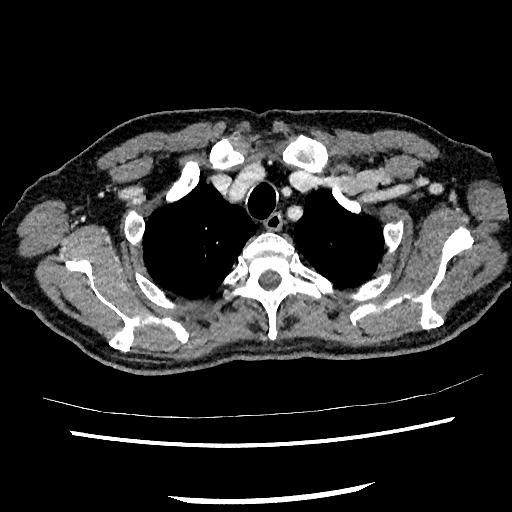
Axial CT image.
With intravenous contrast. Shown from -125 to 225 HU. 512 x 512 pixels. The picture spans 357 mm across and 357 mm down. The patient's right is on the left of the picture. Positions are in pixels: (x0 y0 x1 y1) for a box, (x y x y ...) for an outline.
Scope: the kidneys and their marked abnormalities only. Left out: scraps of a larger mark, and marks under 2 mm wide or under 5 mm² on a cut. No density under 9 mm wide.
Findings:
No kidney is on this slice, which lies roughly 22 cm above the level of the kidneys.